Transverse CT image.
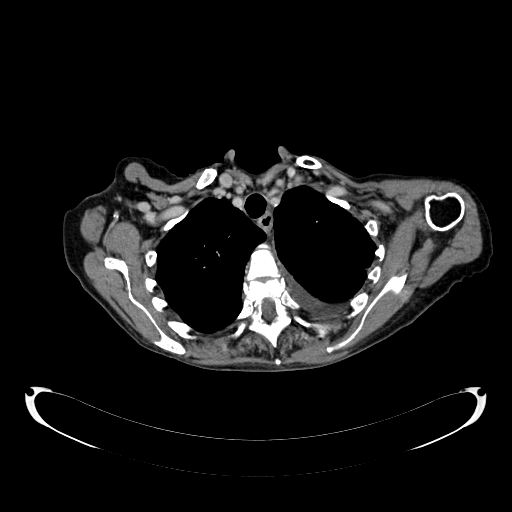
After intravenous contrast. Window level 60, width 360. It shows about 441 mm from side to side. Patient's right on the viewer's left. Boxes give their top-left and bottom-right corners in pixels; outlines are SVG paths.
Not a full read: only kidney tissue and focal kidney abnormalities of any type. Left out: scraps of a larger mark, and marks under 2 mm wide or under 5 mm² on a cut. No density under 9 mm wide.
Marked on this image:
The slice lies above the level of the kidneys, by about 19 cm; no kidney tissue is cut.